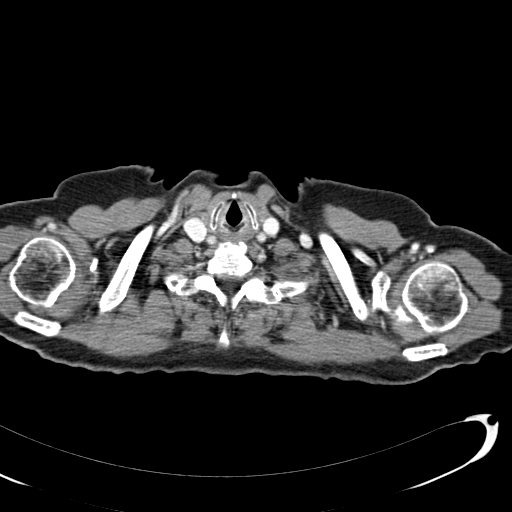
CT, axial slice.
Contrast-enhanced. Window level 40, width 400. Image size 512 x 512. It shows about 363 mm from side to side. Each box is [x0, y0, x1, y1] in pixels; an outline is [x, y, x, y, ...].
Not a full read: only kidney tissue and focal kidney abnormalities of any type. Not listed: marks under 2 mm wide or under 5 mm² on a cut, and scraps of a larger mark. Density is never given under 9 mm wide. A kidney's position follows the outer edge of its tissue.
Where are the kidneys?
No kidney is on this slice, which lies roughly 27 cm above the level of the kidneys.
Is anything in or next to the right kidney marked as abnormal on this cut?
No.
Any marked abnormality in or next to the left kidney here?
No.